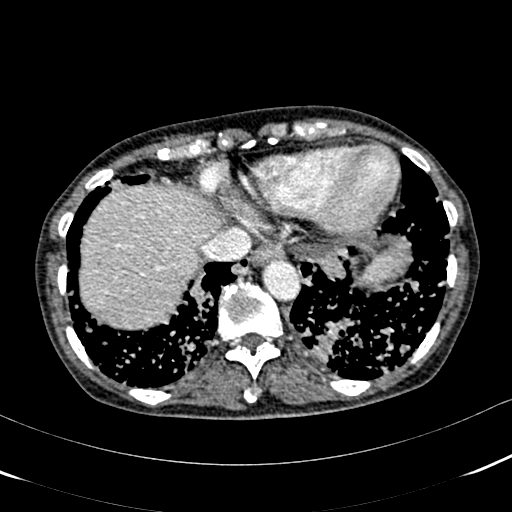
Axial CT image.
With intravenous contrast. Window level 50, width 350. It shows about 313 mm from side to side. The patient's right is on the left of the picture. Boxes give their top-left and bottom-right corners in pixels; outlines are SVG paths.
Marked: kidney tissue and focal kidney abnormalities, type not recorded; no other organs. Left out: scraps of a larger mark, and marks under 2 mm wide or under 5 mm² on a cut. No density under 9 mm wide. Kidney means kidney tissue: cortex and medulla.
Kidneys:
This slice is roughly 3 cm above the level of the kidneys and shows no kidney.